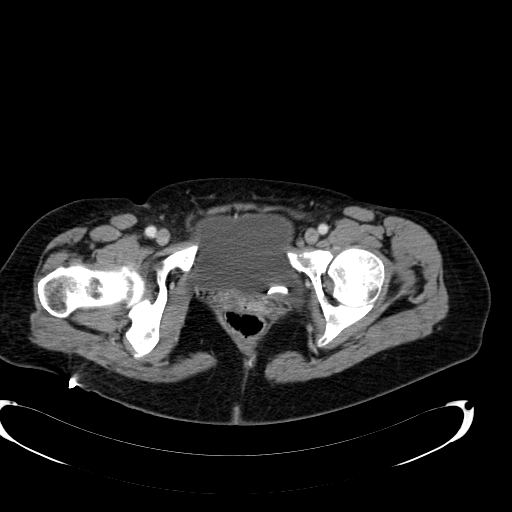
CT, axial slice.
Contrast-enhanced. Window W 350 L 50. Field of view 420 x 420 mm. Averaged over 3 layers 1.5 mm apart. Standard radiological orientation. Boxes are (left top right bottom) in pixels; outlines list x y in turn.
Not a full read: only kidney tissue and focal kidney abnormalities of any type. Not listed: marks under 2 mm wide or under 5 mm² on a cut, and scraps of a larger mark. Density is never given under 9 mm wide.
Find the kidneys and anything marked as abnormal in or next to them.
The slice lies below the level of the kidneys, by roughly 19 cm; no kidney tissue is cut.